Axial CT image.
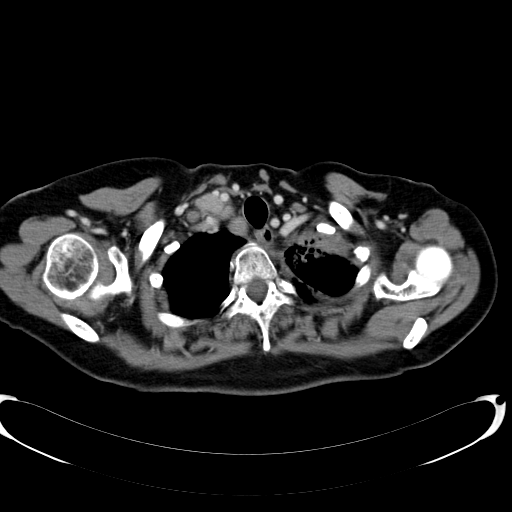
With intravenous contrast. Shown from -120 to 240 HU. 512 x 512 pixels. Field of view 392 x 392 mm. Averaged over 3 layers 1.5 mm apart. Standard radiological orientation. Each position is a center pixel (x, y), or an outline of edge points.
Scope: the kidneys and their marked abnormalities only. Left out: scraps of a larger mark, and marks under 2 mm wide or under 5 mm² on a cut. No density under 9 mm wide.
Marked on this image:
This slice is about 24 cm above the level of the kidneys and shows no kidney.